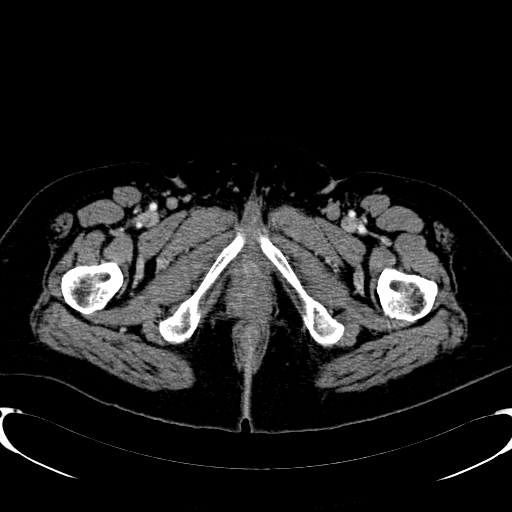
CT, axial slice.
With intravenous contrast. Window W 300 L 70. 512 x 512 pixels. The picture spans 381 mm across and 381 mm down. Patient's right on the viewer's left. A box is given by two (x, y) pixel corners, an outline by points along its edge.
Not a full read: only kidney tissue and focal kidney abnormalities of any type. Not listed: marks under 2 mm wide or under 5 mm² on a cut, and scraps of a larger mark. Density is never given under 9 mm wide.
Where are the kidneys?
No kidney is on this slice, which lies roughly 21 cm below the level of the kidneys.
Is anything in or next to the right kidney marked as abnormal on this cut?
No.
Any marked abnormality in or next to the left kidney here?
No.